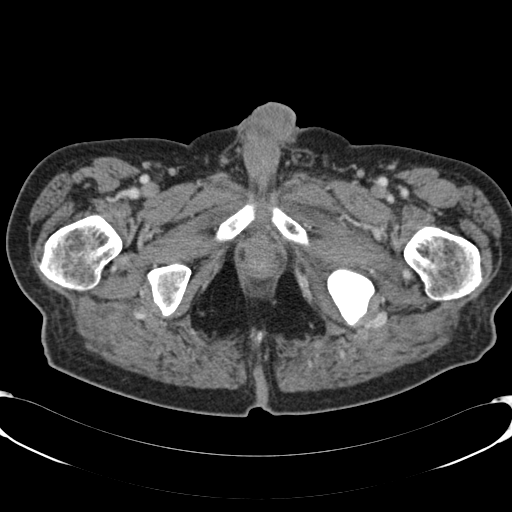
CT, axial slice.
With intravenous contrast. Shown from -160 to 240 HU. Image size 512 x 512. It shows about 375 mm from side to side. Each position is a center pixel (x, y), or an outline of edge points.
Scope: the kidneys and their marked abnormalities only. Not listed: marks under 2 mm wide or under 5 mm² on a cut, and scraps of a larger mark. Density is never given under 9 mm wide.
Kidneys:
No kidney is on this slice, which lies about 21 cm below the level of the kidneys.